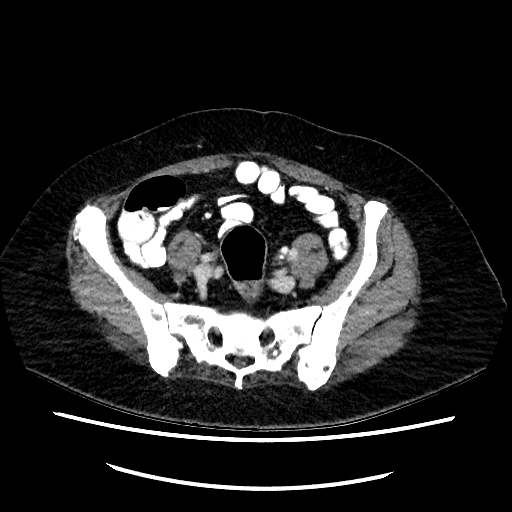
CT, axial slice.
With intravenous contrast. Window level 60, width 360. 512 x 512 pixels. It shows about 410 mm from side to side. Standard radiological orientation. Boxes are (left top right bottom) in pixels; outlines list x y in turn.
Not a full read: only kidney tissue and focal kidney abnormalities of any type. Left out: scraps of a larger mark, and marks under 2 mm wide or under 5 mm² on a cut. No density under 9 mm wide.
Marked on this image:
No kidney is on this slice, which lies roughly 4 cm below the level of the kidneys.